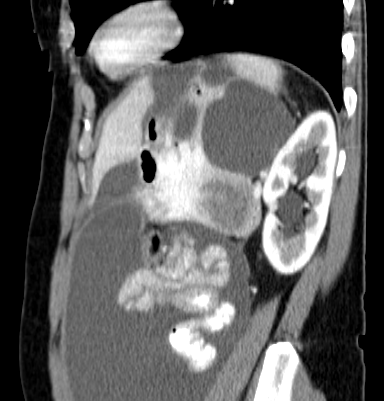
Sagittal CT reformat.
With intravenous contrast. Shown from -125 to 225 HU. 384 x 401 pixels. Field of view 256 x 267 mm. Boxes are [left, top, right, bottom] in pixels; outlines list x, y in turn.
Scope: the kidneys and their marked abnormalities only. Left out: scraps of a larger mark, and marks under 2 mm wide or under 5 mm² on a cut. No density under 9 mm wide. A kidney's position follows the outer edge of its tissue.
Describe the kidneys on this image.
Left kidney [260, 108, 339, 277].
No focal abnormality is marked in the left kidney on this image.